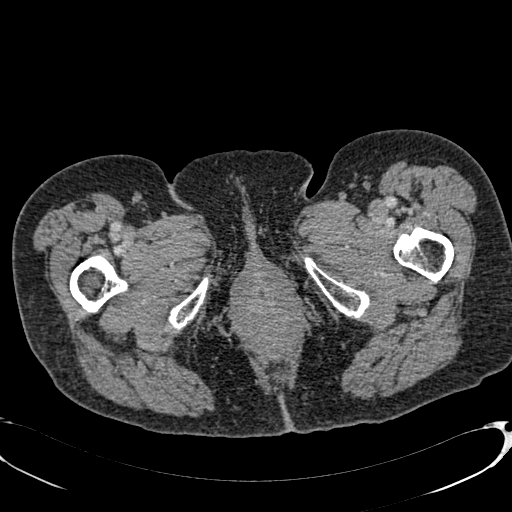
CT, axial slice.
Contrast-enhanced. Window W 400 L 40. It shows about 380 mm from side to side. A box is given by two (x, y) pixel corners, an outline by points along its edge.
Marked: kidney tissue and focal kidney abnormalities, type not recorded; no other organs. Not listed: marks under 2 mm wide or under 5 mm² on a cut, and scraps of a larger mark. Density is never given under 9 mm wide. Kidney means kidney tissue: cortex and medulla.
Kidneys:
No kidney is on this slice, which lies roughly 19 cm below the level of the kidneys.